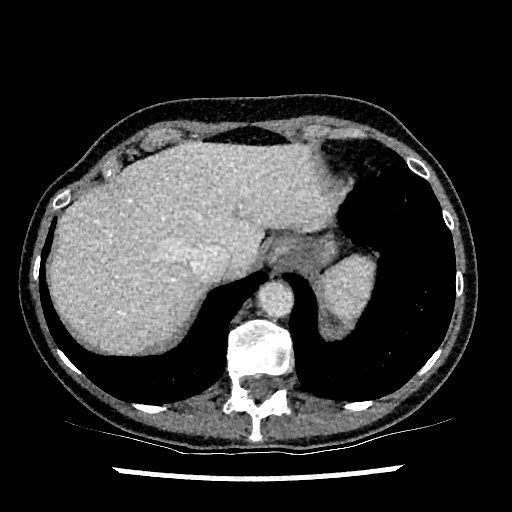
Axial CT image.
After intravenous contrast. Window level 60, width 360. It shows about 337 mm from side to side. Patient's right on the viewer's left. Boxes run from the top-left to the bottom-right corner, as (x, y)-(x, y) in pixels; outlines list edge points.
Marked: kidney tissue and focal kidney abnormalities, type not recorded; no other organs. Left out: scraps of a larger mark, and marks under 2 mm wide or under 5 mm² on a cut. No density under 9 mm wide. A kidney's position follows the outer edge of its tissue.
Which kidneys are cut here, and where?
The slice lies above the level of the kidneys, by less than 3 cm; no kidney tissue is cut.
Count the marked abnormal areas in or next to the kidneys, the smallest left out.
None.